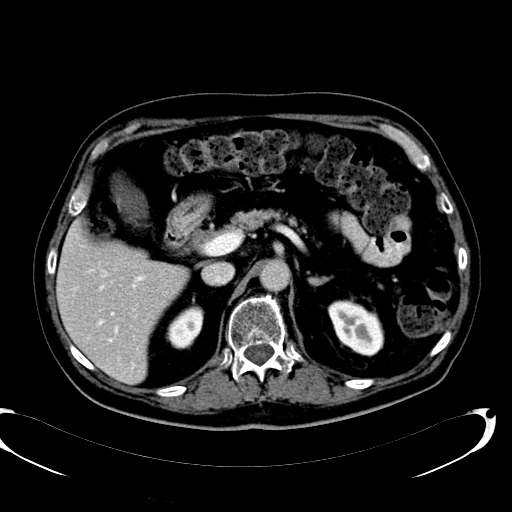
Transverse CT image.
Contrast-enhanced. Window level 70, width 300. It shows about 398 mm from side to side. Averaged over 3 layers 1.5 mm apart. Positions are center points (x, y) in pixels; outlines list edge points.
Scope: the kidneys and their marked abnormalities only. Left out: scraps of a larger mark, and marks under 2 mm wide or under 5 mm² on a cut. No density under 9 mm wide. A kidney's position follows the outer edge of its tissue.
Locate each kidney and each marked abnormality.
Right kidney tissue: outline (192, 307) (200, 307) (203, 310) (203, 324) (201, 330) (191, 345) (185, 348) (177, 348) (172, 345) (170, 342) (168, 336) (169, 327) (178, 315), cut through its upper third. Left kidney tissue: outline (338, 301) (347, 301) (359, 305) (379, 318) (383, 334) (383, 346) (379, 351) (370, 356) (362, 355) (357, 353) (338, 339) (328, 313) (329, 305), cut through its upper third.
No lesion is recorded in either kidney on this cut.